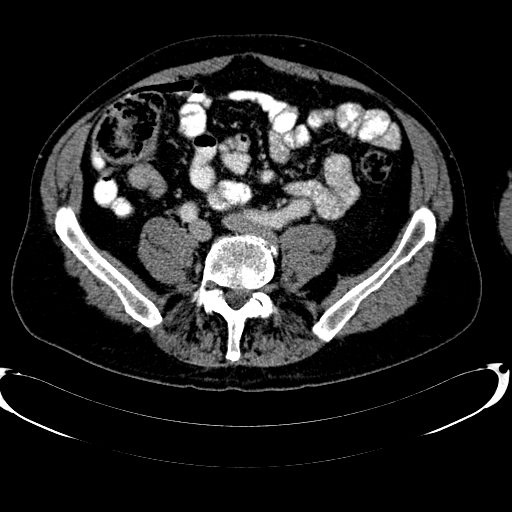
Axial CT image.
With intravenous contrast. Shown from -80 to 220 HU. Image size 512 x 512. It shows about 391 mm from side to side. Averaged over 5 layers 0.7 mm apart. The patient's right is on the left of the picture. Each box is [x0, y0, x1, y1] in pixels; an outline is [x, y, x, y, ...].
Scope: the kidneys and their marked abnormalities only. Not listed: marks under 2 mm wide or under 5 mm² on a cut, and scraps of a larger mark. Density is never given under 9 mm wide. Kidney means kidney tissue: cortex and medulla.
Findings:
This slice is about 3 cm below the level of the kidneys and shows no kidney.